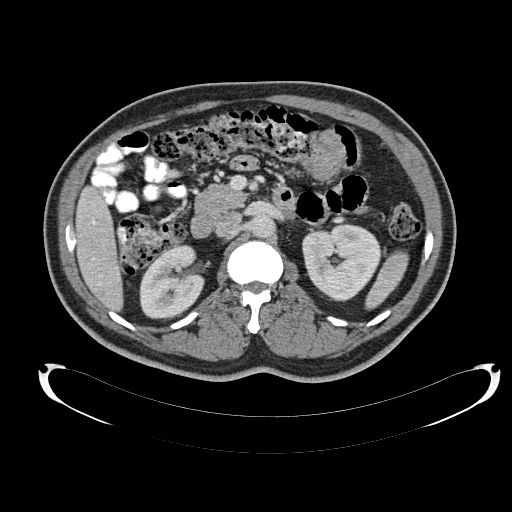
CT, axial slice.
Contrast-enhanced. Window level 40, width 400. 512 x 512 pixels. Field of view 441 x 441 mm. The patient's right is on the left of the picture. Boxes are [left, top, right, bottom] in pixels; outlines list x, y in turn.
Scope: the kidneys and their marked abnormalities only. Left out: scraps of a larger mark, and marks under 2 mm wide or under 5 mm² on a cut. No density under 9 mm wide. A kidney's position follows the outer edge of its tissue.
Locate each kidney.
Right kidney tissue: [138, 244, 205, 320]; the slice crosses its middle third. Left kidney tissue: [301, 223, 383, 303].
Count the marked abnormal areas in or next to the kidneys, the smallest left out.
None.
No focal abnormality is recorded in either kidney on this cut.